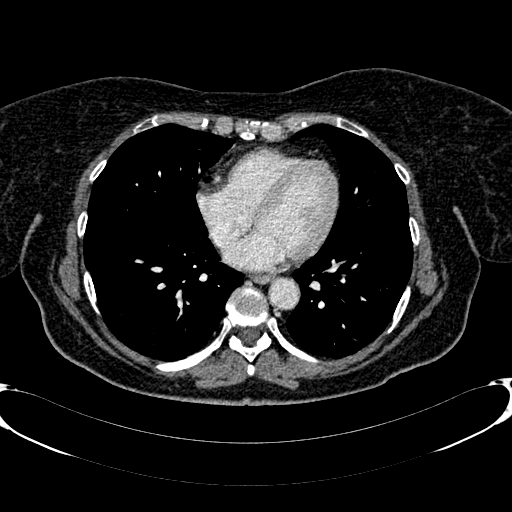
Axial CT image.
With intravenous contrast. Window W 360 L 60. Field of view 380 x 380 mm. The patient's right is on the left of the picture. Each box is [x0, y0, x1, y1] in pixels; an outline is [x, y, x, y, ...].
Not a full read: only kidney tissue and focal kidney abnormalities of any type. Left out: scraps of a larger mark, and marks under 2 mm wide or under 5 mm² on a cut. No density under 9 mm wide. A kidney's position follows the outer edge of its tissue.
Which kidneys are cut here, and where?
No kidney is on this slice, which lies roughly 10 cm above the level of the kidney.
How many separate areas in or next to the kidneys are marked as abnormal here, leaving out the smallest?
None.